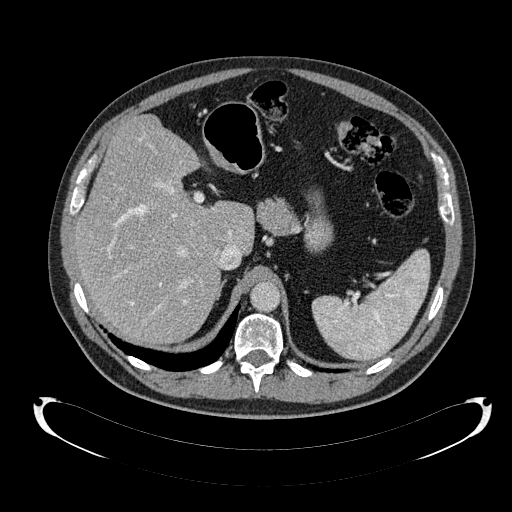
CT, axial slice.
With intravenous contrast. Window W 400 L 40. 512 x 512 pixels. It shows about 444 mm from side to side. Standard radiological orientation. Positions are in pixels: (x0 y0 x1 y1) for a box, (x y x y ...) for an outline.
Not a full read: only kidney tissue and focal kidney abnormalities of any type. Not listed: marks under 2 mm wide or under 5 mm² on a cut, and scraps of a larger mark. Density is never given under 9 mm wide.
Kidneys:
The slice lies above the level of the kidneys, by less than 3 cm; no kidney tissue is cut.